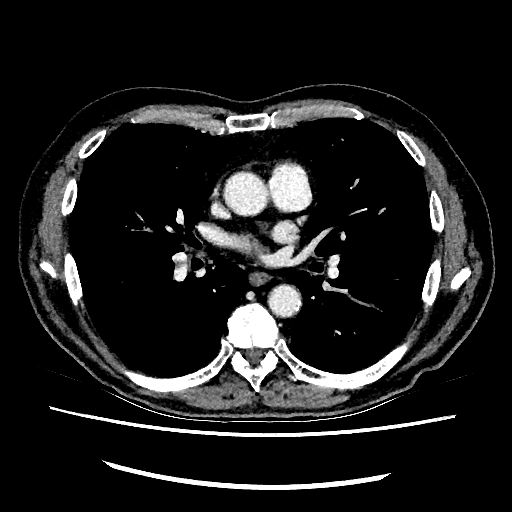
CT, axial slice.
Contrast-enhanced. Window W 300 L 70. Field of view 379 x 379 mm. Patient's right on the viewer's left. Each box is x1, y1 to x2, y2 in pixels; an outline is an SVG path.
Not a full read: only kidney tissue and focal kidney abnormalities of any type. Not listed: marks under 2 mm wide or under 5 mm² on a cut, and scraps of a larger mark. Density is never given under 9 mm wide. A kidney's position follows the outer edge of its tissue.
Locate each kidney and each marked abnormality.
No kidney is on this slice, which lies roughly 14 cm above the level of the kidneys.